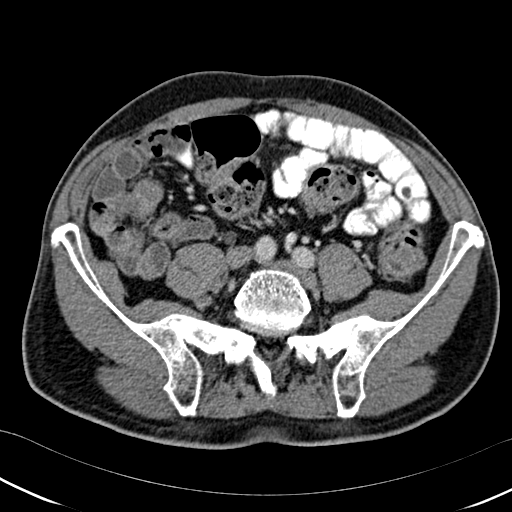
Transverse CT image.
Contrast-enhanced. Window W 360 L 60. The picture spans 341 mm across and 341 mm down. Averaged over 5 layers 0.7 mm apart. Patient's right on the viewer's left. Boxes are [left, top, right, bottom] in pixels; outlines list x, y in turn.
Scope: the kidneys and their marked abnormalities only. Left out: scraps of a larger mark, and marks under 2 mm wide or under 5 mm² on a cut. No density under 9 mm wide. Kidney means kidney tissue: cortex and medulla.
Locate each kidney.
This slice is roughly 7 cm below the level of the kidneys and shows no kidney.
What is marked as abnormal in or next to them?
None.